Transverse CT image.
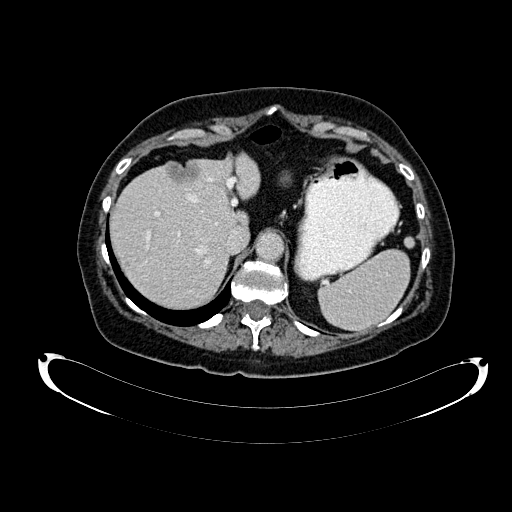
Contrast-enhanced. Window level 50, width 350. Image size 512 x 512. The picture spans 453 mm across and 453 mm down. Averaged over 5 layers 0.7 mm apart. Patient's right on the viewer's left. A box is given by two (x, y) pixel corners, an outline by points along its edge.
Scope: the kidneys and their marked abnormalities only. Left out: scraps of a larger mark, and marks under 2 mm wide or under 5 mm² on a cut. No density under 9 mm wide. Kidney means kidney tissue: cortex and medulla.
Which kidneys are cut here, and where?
The slice lies above the level of the kidneys, by less than 3 cm; no kidney tissue is cut.
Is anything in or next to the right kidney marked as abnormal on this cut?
No.
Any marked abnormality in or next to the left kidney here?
No.